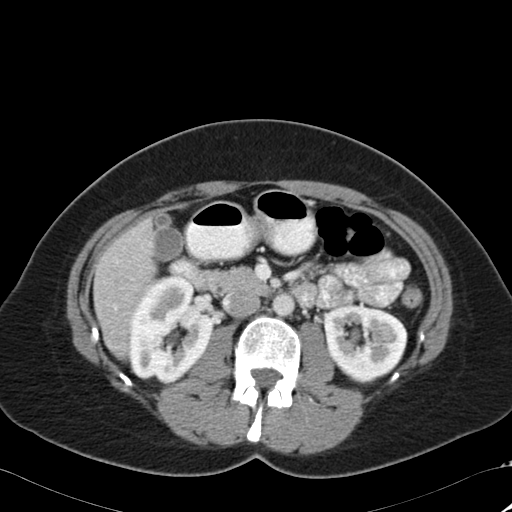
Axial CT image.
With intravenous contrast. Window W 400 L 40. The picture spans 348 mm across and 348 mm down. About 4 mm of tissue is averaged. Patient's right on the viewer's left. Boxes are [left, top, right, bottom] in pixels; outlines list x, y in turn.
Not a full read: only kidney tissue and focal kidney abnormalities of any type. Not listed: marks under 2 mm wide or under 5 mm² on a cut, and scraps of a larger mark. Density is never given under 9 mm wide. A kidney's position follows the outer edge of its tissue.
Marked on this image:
Right kidney [128, 275, 215, 384]. The left renal parenchyma is at [323, 305, 409, 383].
No focal abnormality is marked in either kidney on this image.